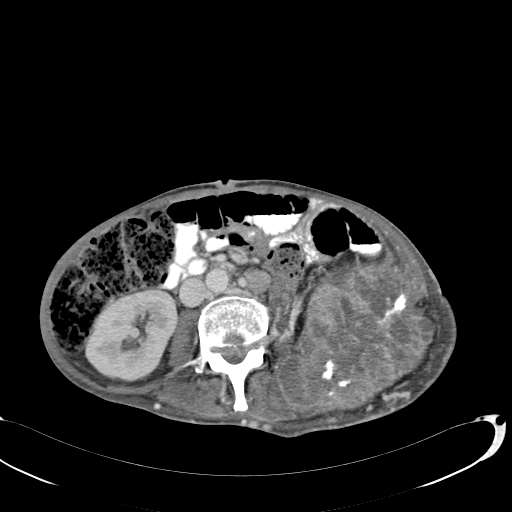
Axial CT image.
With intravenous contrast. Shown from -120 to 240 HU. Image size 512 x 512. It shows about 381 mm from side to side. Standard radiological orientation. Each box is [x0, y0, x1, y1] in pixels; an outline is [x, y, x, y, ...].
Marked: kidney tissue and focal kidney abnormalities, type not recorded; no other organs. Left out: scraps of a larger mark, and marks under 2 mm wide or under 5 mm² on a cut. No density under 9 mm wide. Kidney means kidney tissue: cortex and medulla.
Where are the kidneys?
Right kidney [84, 288, 179, 383]. The left renal fossa holds no kidney.
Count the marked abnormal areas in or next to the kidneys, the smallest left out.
None.
No focal abnormality is marked in the right kidney on this image.